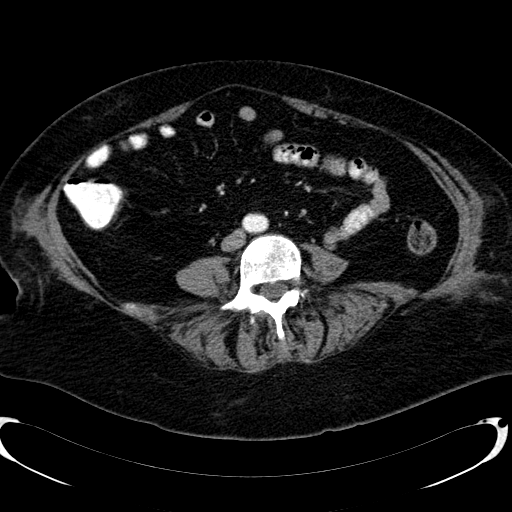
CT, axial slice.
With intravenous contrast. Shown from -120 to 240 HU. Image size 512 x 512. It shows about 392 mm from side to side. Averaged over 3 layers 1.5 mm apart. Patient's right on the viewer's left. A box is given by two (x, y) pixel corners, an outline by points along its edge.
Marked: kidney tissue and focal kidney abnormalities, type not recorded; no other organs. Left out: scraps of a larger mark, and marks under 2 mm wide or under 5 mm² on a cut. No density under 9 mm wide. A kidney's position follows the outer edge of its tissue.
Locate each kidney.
No kidney is on this slice, which lies less than 3 cm below the level of the kidneys.
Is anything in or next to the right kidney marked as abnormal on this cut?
No.
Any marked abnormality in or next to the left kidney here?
No.